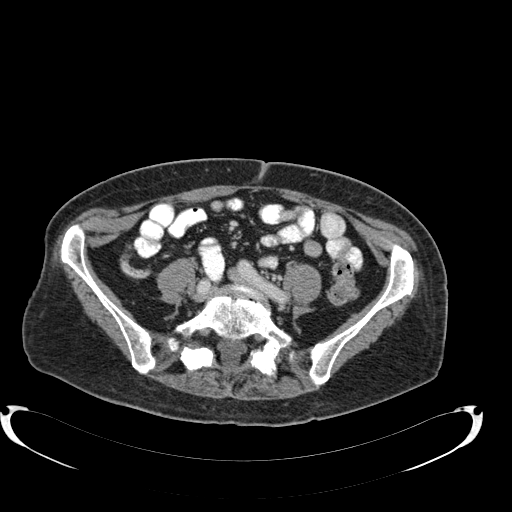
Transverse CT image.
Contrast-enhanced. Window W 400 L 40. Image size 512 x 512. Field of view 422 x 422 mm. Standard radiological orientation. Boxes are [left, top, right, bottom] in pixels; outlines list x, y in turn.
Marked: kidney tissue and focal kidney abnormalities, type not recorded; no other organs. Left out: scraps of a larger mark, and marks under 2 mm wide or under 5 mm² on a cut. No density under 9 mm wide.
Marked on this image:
No kidney is on this slice, which lies about 6 cm below the level of the kidneys.